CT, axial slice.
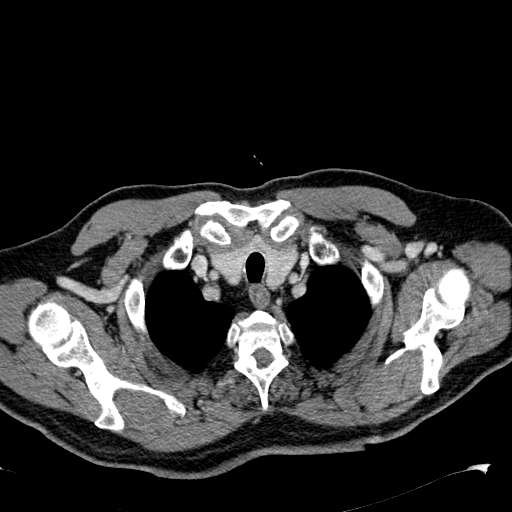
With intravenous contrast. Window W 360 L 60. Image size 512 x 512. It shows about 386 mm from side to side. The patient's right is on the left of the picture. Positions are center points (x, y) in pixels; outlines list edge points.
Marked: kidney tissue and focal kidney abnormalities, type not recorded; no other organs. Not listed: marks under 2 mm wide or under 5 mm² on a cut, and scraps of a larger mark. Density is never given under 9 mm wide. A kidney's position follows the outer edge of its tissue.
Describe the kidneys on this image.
No kidney is on this slice, which lies roughly 29 cm above the level of the kidney.